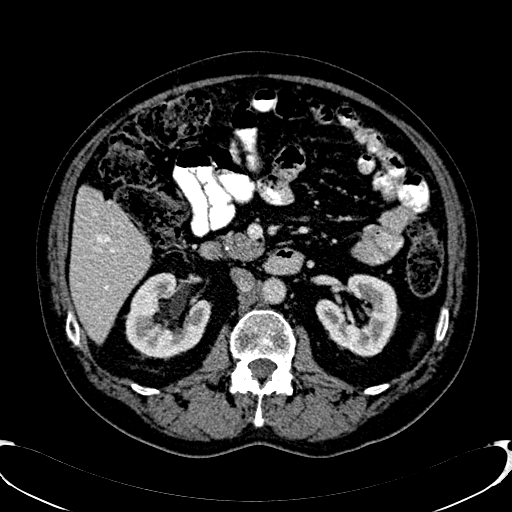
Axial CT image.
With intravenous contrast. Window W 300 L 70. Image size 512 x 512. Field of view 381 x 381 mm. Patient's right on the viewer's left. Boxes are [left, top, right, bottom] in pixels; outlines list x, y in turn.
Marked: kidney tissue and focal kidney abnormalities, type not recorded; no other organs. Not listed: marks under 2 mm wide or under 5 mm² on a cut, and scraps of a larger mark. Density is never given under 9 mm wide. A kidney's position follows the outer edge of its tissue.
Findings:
The right renal parenchyma is at [124, 271, 213, 359]; the slice crosses its interpolar region. Left kidney tissue: [314, 272, 400, 358]; the slice crosses its interpolar region.
No focal lesion is recorded in either kidney on this cut.